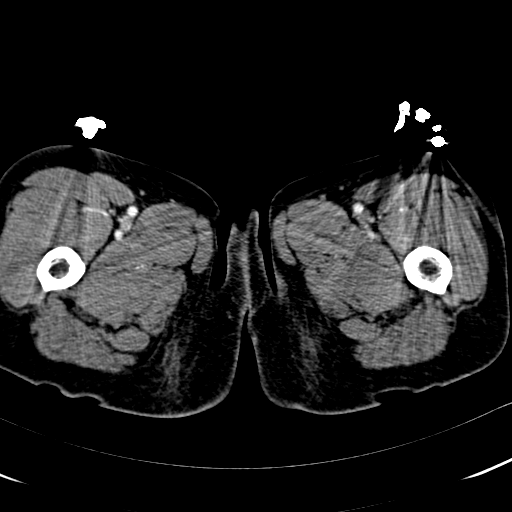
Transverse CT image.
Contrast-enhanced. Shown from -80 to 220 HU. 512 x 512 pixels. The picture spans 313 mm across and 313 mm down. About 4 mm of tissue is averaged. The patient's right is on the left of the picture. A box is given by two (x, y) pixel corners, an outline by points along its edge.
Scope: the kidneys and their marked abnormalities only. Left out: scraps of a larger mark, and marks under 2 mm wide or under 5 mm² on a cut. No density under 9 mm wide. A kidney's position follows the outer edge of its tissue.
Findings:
The slice lies below the level of the kidneys, by roughly 25 cm; no kidney tissue is cut.